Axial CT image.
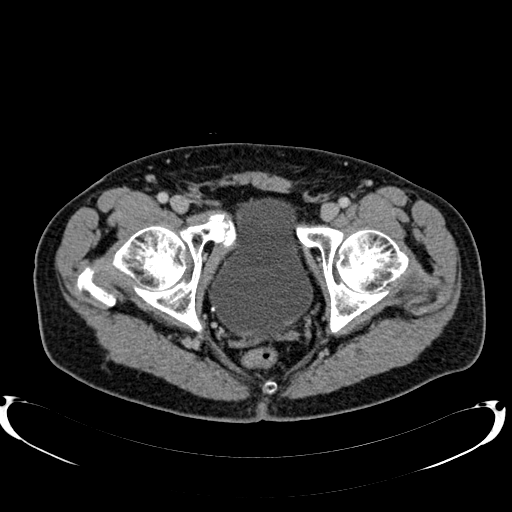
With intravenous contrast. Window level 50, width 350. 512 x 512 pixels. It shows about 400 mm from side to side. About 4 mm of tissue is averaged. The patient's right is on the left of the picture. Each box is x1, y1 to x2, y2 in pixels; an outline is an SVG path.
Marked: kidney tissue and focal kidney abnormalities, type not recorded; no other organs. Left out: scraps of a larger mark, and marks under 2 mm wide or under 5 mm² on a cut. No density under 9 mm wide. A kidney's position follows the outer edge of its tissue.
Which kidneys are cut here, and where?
No kidney is on this slice, which lies about 17 cm below the level of the kidneys.
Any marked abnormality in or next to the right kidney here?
No.
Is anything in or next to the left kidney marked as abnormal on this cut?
No.